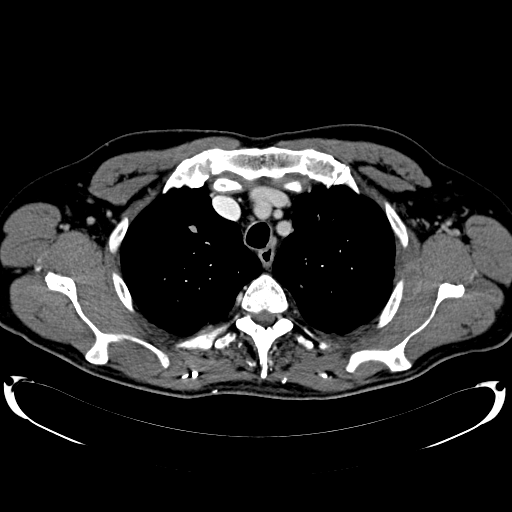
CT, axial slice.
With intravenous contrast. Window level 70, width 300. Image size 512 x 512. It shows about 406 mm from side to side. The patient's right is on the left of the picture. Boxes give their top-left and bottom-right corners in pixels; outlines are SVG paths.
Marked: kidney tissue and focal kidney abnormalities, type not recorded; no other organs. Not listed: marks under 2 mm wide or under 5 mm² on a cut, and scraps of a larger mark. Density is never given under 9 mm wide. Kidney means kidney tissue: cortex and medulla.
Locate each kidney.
No kidney is on this slice, which lies roughly 24 cm above the level of the kidneys.
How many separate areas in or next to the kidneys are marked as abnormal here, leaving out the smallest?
None.